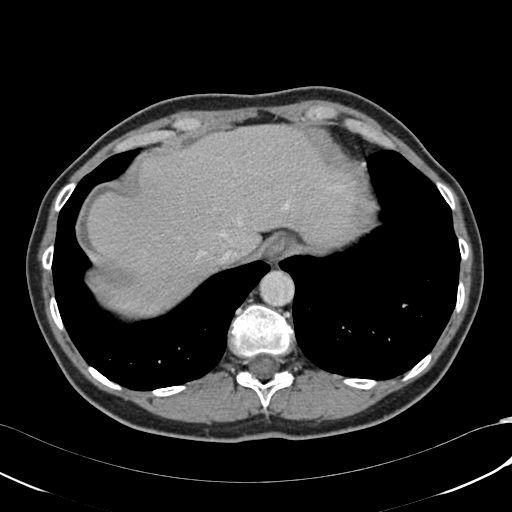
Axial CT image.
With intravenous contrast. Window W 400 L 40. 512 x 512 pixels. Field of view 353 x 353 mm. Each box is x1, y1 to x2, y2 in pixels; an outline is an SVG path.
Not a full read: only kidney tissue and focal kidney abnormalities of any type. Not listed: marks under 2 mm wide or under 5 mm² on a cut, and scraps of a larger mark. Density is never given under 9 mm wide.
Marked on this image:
This slice is about 3 cm above the level of the kidneys and shows no kidney.